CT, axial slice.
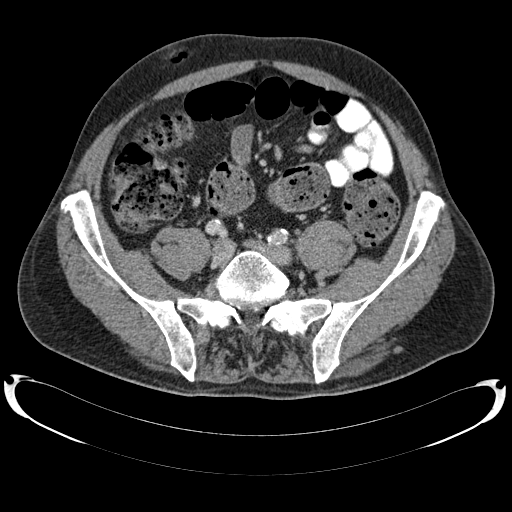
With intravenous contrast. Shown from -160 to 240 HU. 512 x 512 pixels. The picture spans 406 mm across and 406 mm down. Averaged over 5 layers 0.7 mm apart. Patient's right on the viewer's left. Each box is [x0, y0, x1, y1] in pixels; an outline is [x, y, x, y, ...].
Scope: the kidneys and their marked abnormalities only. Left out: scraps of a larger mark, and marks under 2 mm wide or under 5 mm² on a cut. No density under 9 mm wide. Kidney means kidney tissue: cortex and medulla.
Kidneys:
The slice lies below the level of the kidneys, by roughly 6 cm; no kidney tissue is cut.